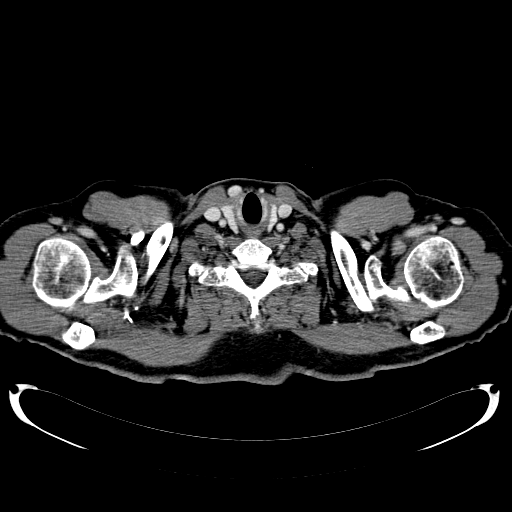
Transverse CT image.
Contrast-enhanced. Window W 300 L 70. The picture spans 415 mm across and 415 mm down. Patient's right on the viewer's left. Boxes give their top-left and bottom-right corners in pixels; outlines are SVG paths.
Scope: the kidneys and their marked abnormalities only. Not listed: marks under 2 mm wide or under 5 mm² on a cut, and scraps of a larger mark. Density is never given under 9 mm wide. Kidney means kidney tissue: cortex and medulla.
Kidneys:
The slice lies above the level of the kidneys, by roughly 26 cm; no kidney tissue is cut.